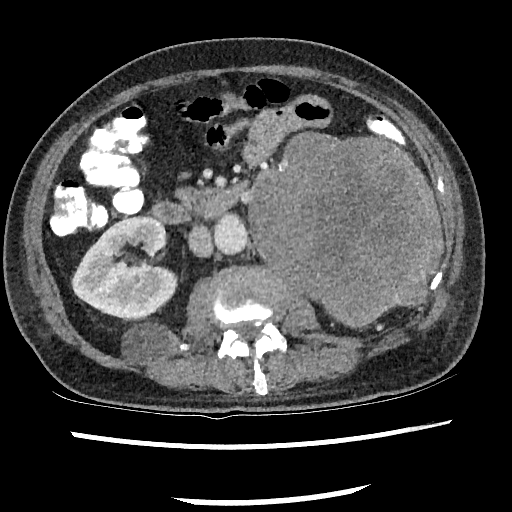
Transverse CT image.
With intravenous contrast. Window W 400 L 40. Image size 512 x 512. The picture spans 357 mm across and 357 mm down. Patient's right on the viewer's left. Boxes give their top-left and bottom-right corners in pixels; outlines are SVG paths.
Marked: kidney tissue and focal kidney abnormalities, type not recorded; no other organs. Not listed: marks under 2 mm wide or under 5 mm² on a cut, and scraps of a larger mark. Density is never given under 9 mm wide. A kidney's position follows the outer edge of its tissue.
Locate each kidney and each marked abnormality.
Right kidney tissue: x1=71 y1=216 x2=181 y2=322, cut through its interpolar region. No left kidney tissue is outlined on this cut, only the lesion.
- The left kidney has a lesion of 146 mm, outline M301 132H312L323 136L338 137L343 139L387 138L400 145L416 163L419 168L421 176L430 191L438 215L440 216L441 234L443 236L444 242V252L442 253L436 266L435 272L424 292V299L419 305L393 307L384 311V313H380L378 318L375 321L367 324V326L364 327L365 328H354L342 323L323 303H314L316 302L311 301L314 299L308 296L293 293L278 278L271 261L257 244L248 211V200L260 174L266 169H274L278 166L283 149L287 142L292 137Z; about 50 HU inside.
The right kidney shows no marked lesion here.